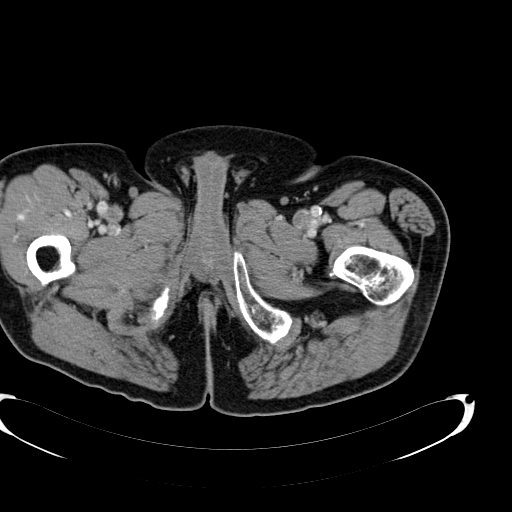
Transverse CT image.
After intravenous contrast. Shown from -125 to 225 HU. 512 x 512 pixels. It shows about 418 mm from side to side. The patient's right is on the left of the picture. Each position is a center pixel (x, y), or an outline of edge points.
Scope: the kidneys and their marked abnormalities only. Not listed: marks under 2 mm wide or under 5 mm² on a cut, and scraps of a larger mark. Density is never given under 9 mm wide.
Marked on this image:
The slice lies below the level of the kidneys, by about 21 cm; no kidney tissue is cut.